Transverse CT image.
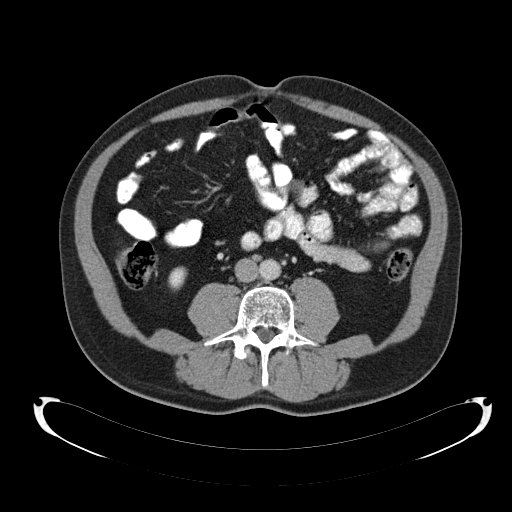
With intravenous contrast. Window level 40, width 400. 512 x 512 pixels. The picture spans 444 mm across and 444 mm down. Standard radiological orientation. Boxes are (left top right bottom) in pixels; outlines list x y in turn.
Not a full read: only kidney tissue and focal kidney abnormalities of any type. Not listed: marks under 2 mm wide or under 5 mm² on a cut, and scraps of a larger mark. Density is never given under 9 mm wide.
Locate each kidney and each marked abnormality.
Right kidney tissue: outline (176 269 183 269 185 273 181 286 173 289 170 285 169 278 172 271), cut through its lower pole. The left kidney ends at about this level.
The right kidney shows no marked focal abnormality here.